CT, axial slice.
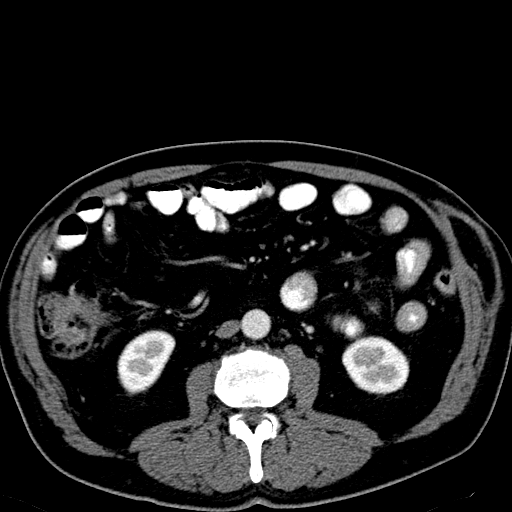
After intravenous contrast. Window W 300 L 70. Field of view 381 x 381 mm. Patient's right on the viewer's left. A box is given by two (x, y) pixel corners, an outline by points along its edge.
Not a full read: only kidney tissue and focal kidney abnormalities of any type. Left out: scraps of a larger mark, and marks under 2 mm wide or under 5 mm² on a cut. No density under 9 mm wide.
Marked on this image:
Right kidney tissue: (116, 329)-(177, 396), cut through its lower pole. Left kidney (341, 334)-(411, 396), at the level of its lower pole.
No focal lesion is recorded in either kidney on this cut.